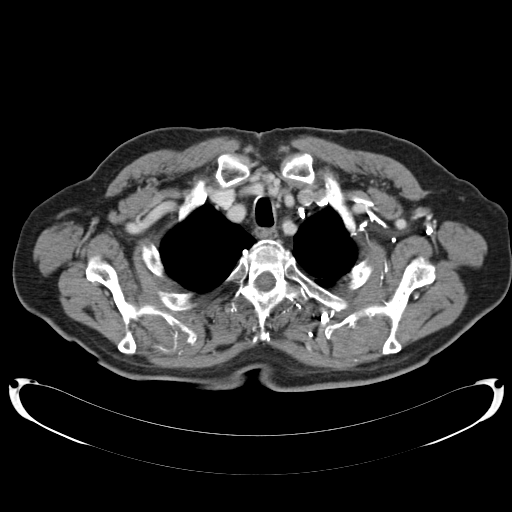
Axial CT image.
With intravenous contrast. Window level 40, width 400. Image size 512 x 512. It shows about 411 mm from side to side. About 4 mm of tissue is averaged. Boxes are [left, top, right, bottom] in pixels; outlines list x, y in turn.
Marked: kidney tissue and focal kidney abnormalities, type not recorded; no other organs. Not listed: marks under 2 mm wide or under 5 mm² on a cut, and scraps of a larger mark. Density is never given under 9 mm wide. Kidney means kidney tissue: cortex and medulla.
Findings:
No kidney is on this slice, which lies roughly 24 cm above the level of the kidneys.